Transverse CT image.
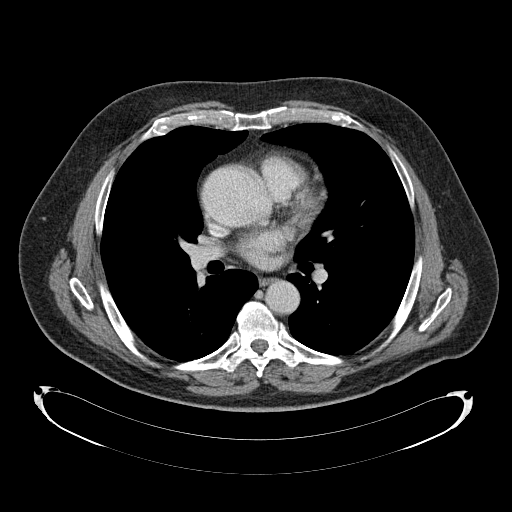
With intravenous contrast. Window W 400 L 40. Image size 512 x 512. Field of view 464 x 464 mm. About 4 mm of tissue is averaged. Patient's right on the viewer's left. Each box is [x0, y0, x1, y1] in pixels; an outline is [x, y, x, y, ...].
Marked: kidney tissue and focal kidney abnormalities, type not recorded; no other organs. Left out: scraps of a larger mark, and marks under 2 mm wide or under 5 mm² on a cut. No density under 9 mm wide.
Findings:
No kidney is on this slice, which lies roughly 14 cm above the level of the kidneys.